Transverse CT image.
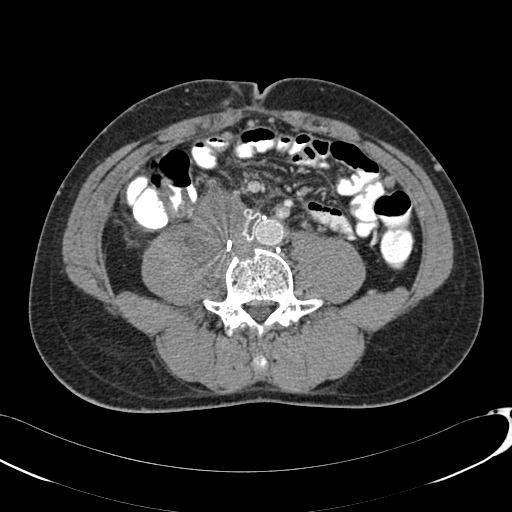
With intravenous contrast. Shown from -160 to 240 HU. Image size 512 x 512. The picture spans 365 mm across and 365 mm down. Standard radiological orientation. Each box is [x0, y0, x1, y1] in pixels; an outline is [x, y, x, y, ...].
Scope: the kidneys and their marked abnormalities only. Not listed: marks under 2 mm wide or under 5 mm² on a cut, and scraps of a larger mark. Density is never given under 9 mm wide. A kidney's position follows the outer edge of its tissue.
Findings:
No kidney is on this slice, which lies less than 3 cm below the level of the kidneys.